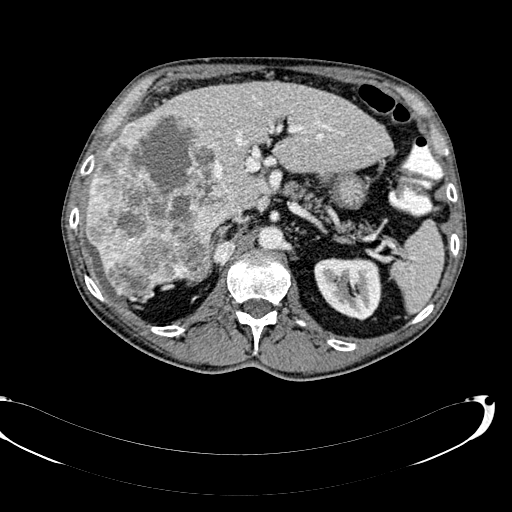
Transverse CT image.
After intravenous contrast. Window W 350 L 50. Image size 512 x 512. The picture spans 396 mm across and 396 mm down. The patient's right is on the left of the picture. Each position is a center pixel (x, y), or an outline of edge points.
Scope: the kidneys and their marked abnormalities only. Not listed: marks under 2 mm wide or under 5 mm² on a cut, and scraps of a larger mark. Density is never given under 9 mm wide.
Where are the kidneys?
The right kidney is absent. Left kidney tissue: outline (328, 259) (368, 260) (374, 262) (378, 266) (381, 284) (381, 295) (378, 308) (370, 317) (365, 319) (349, 317) (348, 315) (337, 312) (327, 303) (321, 291) (319, 290) (317, 280) (315, 279) (315, 265) (319, 261), cut through its upper pole.
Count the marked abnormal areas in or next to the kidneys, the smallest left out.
None.
No focal abnormality is marked in the left kidney on this image.